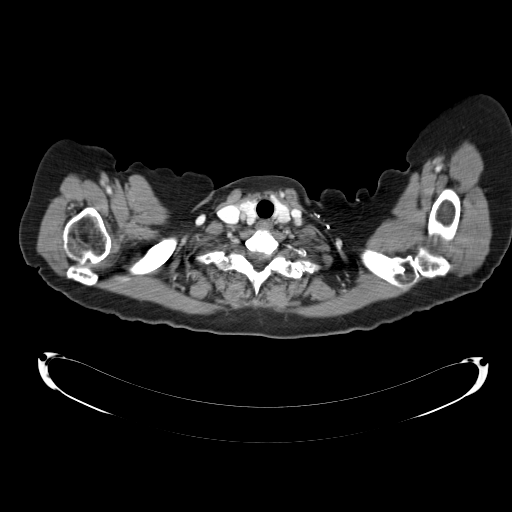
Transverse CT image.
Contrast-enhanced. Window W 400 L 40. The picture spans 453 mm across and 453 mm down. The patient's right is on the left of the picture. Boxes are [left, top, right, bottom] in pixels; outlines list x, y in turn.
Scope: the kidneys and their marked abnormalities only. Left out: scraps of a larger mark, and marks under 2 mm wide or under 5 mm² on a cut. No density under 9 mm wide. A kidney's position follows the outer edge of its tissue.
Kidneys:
This slice is about 27 cm above the level of the kidneys and shows no kidney.